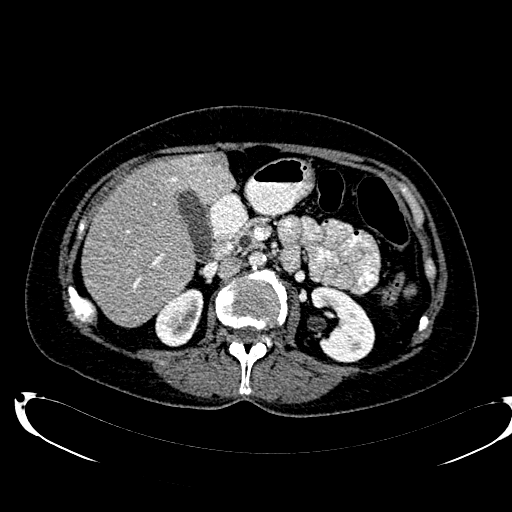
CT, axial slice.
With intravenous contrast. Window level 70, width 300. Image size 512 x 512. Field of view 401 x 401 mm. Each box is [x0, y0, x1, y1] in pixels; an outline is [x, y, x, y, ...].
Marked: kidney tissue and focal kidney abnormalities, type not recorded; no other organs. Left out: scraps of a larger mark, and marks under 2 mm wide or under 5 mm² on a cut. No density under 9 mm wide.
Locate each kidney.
Right kidney tissue: [155, 289, 205, 348], at the level of its upper pole. Left kidney [310, 285, 377, 364]; the slice crosses its interpolar region.
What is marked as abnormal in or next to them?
No focal abnormality is marked in either kidney on this image.